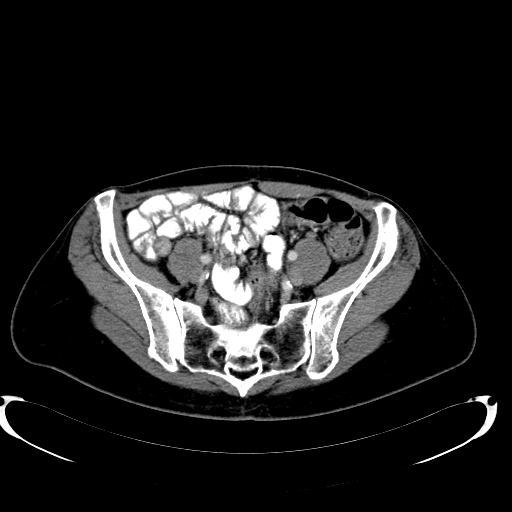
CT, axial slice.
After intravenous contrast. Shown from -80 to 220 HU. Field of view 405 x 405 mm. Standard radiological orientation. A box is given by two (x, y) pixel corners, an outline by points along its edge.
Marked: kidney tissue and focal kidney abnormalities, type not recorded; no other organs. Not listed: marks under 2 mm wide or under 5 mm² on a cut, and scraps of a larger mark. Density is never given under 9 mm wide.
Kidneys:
No kidney is on this slice, which lies about 9 cm below the level of the kidney.